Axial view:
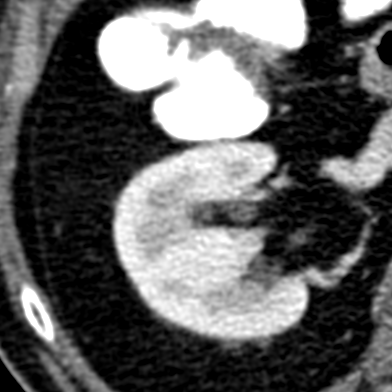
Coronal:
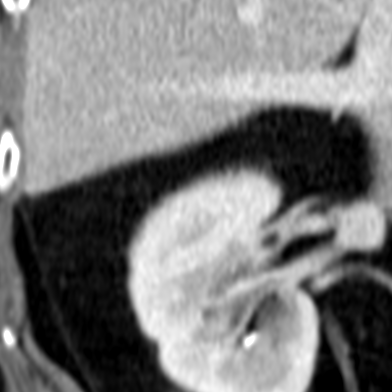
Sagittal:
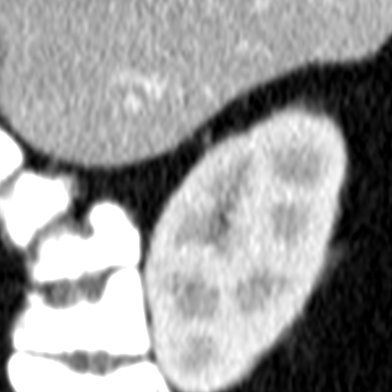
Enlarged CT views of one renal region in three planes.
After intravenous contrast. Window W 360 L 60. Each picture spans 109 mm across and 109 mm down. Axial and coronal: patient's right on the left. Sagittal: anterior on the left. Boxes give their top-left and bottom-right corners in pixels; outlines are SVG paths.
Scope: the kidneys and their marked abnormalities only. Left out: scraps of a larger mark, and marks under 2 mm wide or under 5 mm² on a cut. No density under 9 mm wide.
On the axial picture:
Right kidney tissue: outline M208 143H265L266 151L274 157L271 174L267 175L263 182H258L253 192L242 198H231L229 203H220L217 198H213L210 203H203L198 208L197 221L205 227H219L221 232H229L236 239L243 241L245 245V268L243 272L248 279L273 281L299 276L305 282L303 314L294 326L283 329L280 334L267 336L263 339H225L221 336L190 334L186 329L173 326L157 310H152L151 304L141 297L138 283L131 279L130 273L125 270V265L120 262L117 249L112 244V220L115 216L117 200L122 196L125 189L133 183V178L139 177L145 169L155 164H165L173 156H180L182 154L179 151L207 148Z, at the level of its middle third.
No focal abnormality is marked in the right kidney on this image.
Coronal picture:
Right kidney tissue: outline M237 175H258L266 178L276 190V205L273 216L266 222L264 231L265 246L260 266L256 271L257 282L253 287L256 292L248 294L245 292L248 286L236 285L223 297L235 308L246 312L247 325L243 345L250 347L256 334L257 318L262 311L274 307L280 286L303 289L309 295L318 318L319 338L312 374L304 391H194L183 386L162 364L157 346L145 330L133 298L135 243L155 211L171 199L203 182L215 177Z.
No focal abnormality is marked in the right kidney on this image.
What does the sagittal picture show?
Right kidney tissue: outline M294 110L333 122L340 134L346 152L345 182L340 189L333 238L323 265L308 298L287 330L277 342L255 361L243 376L213 391H184L174 384L168 375L153 342L151 313L145 286V266L152 238L170 199L207 155L221 144L248 132L274 115Z.
No focal lesion is recorded in the right kidney on this cut.